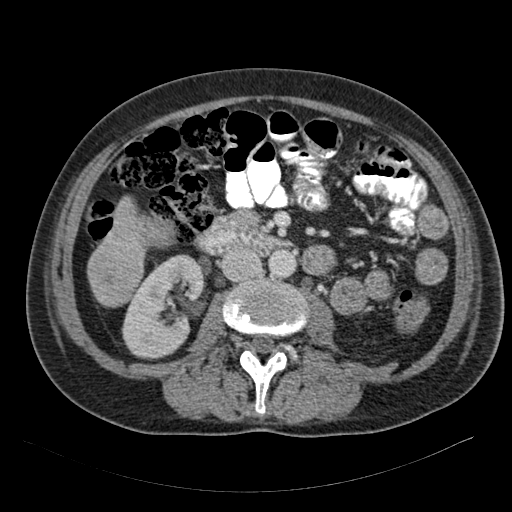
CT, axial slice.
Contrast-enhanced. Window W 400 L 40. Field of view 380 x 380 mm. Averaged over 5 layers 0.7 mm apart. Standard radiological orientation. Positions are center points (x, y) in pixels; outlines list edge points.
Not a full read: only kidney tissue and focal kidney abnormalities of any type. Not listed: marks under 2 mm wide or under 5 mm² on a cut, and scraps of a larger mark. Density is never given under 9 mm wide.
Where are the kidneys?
Right kidney tissue: outline (179, 255) (188, 256) (197, 264) (199, 264) (204, 280) (201, 295) (199, 292) (195, 300) (189, 302) (186, 297) (187, 290) (185, 285) (182, 283) (178, 283) (174, 285) (169, 290) (168, 293) (169, 306) (162, 313) (160, 320) (163, 324) (169, 325) (176, 318) (181, 317) (189, 325) (188, 339) (175, 351) (165, 356) (156, 358) (142, 357) (137, 355) (128, 348) (124, 338) (123, 322) (125, 319) (127, 309) (130, 307) (138, 289) (139, 290) (141, 285) (143, 285) (143, 281) (145, 281) (147, 277) (166, 260) (172, 259) (172, 257) (176, 257). No left kidney on this image.
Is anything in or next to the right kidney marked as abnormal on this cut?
No. No focal lesion is recorded in the right kidney on this cut.
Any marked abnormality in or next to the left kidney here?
No.